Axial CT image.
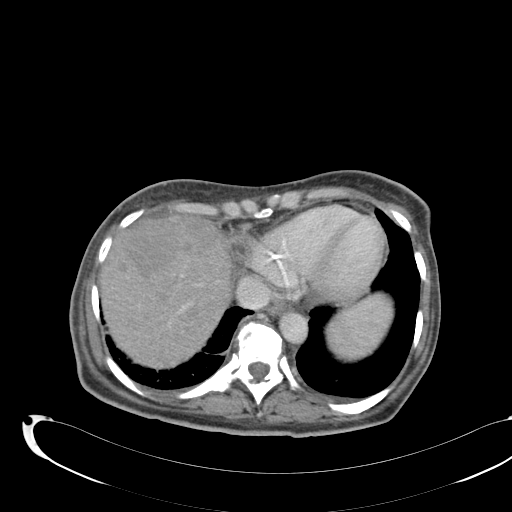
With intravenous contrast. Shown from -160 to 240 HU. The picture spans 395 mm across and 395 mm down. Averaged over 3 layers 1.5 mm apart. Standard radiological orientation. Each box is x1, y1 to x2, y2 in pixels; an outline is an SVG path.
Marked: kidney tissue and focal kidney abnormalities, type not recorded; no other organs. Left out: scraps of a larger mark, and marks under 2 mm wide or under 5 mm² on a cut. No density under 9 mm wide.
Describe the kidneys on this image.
This slice is roughly 3 cm above the level of the kidneys and shows no kidney.